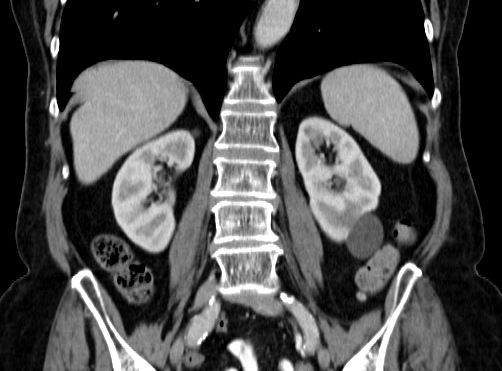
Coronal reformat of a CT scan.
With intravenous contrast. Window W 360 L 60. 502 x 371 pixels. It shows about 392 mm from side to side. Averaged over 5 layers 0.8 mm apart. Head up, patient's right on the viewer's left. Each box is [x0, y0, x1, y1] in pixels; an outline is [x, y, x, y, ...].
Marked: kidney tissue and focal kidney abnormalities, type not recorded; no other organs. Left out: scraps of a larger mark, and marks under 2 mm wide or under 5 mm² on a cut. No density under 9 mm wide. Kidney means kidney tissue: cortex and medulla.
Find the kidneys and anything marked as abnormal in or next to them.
Right kidney [109, 128, 197, 255]. Left kidney tissue: outline [311, 117, 322, 118, 327, 121, 330, 121, 346, 131, 357, 142, 364, 156, 371, 165, 380, 181, 381, 191, 375, 213, 367, 212, 356, 217, 350, 213, 344, 213, 341, 215, 343, 217, 341, 223, 349, 229, 346, 241, 334, 241, 324, 232, 318, 224, 312, 213, 309, 194, 304, 183, 302, 174, 299, 171, 298, 163, 295, 156, 298, 131, 301, 123].
[{"finding": "focal abnormality", "kidney": "right", "site": "medial upper pole", "size": "8 x 6 mm", "location": "[189, 130, 201, 139]"},
{"finding": "focal abnormality", "kidney": "left", "notes": "under 5 mm on this cut", "location": "[304, 128, 310, 135]"},
{"finding": "focal abnormality", "kidney": "left", "site": "lateral lower pole", "size": "40 x 31 mm", "density": "mean about 15 HU, hypodense to the adjacent parenchyma (105 HU)", "location": "[340, 211, 385, 261]"}]